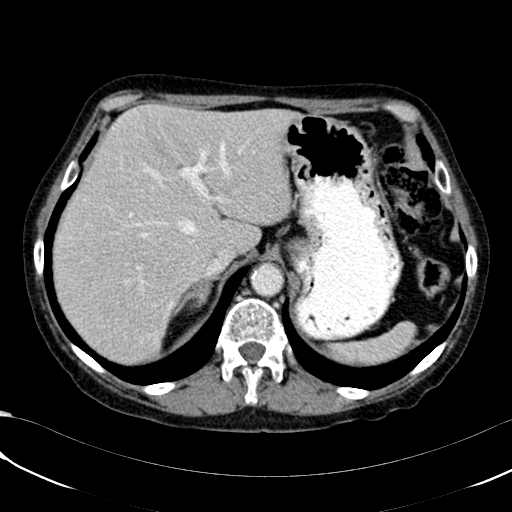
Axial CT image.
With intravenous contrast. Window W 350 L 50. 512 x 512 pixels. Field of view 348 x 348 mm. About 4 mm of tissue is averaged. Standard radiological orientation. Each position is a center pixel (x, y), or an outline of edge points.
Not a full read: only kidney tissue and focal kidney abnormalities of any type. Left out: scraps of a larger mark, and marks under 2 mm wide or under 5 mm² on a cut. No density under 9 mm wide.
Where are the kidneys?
This slice is less than 3 cm above the level of the kidneys and shows no kidney.
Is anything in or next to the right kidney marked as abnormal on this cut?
No.
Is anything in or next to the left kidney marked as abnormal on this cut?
No.